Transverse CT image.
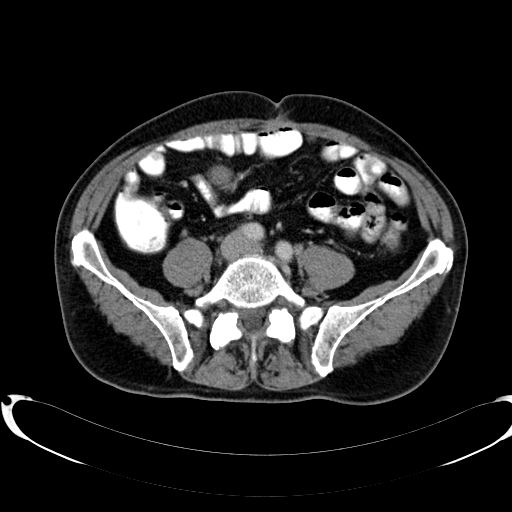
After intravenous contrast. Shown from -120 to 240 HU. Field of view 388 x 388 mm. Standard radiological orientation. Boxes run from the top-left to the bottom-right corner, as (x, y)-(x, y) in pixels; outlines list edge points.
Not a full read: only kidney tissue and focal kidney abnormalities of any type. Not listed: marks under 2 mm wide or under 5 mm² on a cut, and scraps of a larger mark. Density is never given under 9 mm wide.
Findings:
The slice lies below the level of the kidneys, by about 3 cm; no kidney tissue is cut.